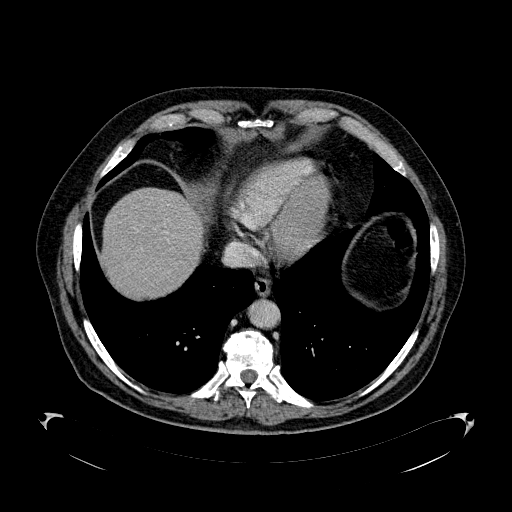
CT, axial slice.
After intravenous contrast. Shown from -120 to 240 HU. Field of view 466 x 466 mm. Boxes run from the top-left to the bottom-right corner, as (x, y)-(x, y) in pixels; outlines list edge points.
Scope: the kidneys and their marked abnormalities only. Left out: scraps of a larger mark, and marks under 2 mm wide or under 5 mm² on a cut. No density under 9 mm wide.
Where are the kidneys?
This slice is roughly 10 cm above the level of the kidneys and shows no kidney.
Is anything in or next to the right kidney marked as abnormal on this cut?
No.
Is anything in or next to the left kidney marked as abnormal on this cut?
No.